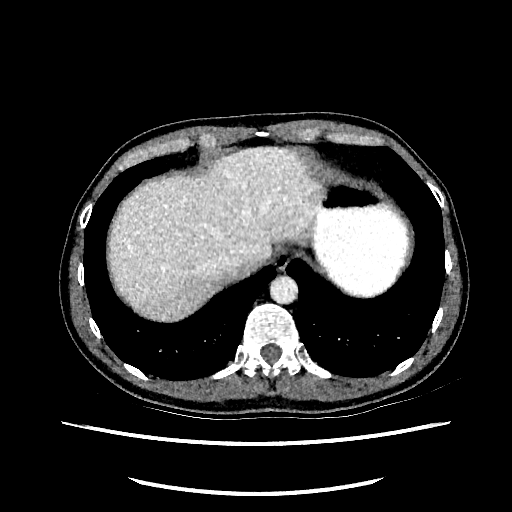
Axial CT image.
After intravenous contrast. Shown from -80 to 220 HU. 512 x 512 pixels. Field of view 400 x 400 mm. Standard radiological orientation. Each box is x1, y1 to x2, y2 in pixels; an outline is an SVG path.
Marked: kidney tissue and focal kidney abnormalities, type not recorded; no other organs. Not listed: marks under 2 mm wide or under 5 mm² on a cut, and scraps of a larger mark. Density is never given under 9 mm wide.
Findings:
The slice lies above the level of the kidneys, by roughly 5 cm; no kidney tissue is cut.